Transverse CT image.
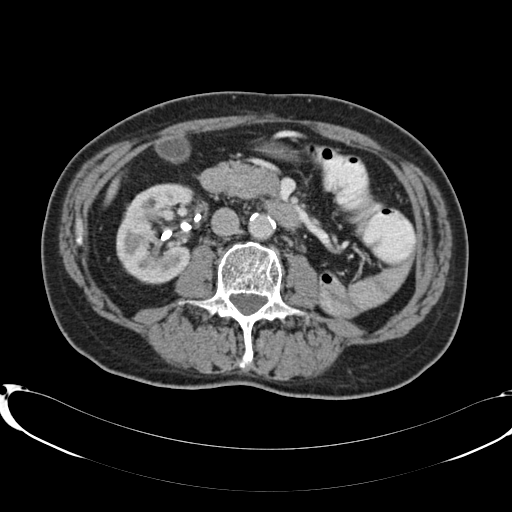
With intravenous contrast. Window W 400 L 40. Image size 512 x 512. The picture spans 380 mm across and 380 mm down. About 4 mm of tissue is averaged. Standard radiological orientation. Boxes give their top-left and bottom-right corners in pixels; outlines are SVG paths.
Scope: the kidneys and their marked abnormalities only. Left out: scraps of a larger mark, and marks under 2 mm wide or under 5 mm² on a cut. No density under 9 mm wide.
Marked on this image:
Right kidney tissue: outline M159 185H179L186 187L192 192V199L188 203L180 202L177 205L171 207L170 209L163 211L158 218L151 223L152 240L150 242V251L152 253H158L161 256L168 249L174 247L175 245H179L180 247H185L189 251L190 259L189 263L183 269V271L180 272L174 278L164 283L151 284L141 282L135 276L129 274L127 270L124 268L123 262L120 260L116 253V237L121 222L123 221L125 213L127 212L128 206L131 204L133 199L137 195L143 193L144 191L149 190L151 187Z; the slice crosses its mid portion. There is no left kidney.
Focal abnormality of the right kidney, anterior part, 7 by 6 mm, at x1=146 y1=197 x2=157 y2=208.